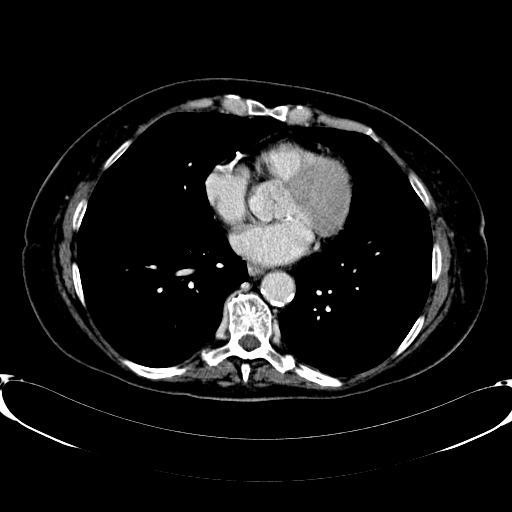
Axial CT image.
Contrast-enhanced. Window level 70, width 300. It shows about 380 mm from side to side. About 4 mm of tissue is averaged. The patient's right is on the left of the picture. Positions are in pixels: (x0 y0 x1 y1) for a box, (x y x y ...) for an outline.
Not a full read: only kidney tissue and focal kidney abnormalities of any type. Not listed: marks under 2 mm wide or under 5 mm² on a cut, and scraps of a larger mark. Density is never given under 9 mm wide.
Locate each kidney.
The slice lies above the level of the kidney, by about 13 cm; no kidney tissue is cut.
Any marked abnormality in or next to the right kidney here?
No.
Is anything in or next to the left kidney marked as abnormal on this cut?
No.